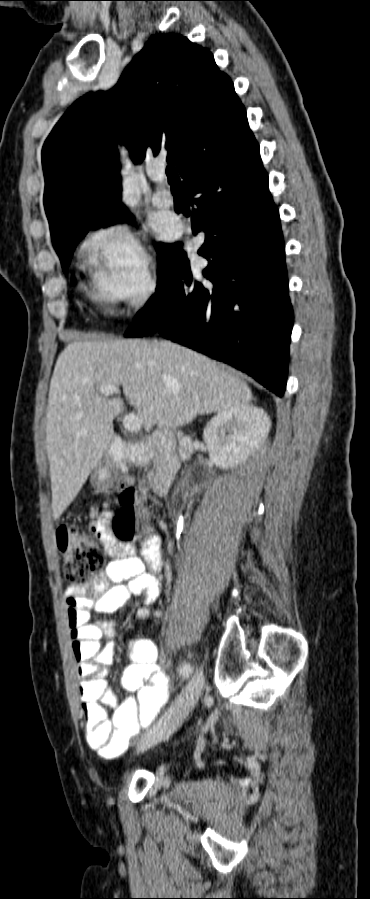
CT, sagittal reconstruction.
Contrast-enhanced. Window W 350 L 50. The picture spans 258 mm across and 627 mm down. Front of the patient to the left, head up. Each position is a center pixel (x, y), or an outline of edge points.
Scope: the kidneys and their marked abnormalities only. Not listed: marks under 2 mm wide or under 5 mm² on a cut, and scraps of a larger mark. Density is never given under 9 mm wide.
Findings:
Right kidney tissue: outline (230, 407) (259, 407) (268, 415) (271, 425) (265, 440) (251, 458) (248, 458) (238, 467) (217, 467) (210, 460) (210, 453) (205, 443) (205, 428) (214, 415) (217, 415) (219, 411) (224, 411).
No focal abnormality is recorded in the right kidney on this cut.